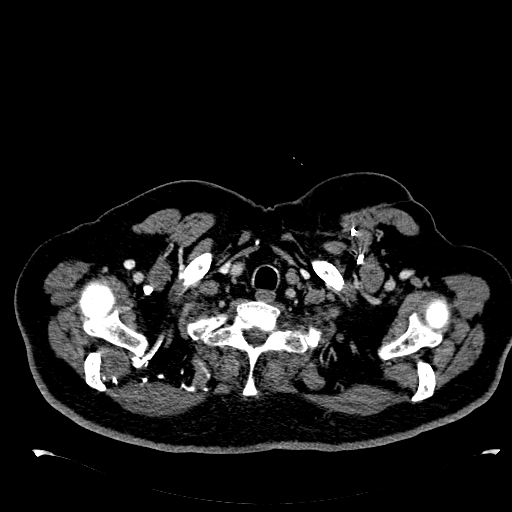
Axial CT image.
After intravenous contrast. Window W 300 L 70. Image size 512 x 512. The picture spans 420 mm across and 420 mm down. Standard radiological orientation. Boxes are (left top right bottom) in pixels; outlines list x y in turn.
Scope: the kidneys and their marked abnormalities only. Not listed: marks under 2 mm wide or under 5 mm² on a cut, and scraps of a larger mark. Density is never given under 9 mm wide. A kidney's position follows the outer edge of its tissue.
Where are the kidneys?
No kidney is on this slice, which lies about 26 cm above the level of the kidneys.
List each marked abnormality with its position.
None.